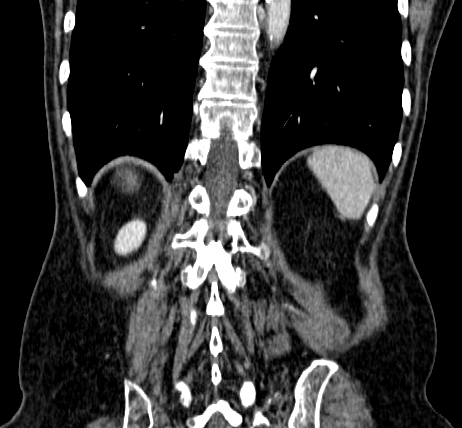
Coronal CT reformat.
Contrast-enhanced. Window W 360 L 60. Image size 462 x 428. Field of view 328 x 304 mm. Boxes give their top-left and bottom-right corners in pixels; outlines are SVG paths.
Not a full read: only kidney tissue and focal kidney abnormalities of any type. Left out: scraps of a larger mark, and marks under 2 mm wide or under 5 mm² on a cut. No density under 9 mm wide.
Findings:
Right kidney x1=114 y1=217 x2=147 y2=255. The left kidney is not seen on this cut.
No abnormality is recorded in the right kidney on this cut.